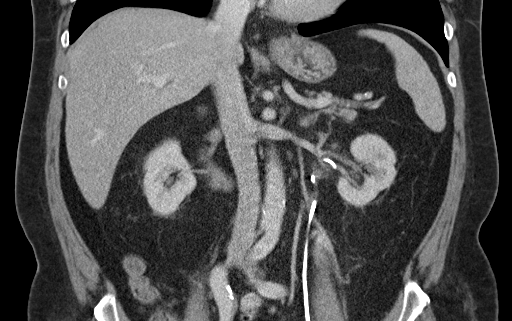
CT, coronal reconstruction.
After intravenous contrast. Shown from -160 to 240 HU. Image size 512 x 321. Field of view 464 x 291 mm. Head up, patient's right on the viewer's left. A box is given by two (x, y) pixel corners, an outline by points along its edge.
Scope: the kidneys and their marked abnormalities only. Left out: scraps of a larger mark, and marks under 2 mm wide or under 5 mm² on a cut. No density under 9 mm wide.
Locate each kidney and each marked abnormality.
Right kidney tissue: (141, 138)-(198, 217). Left kidney tissue: (336, 132)-(398, 208).
No focal lesion is recorded in either kidney on this cut.